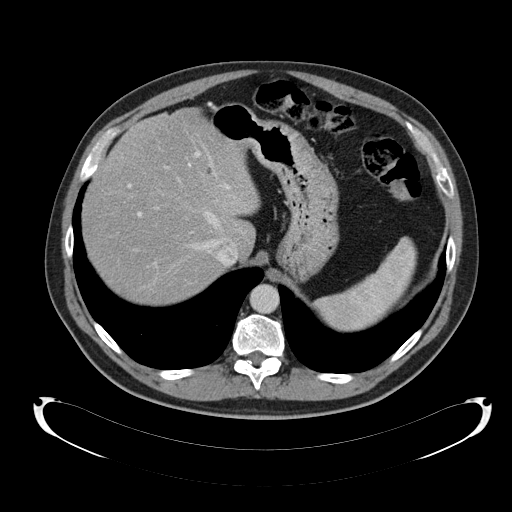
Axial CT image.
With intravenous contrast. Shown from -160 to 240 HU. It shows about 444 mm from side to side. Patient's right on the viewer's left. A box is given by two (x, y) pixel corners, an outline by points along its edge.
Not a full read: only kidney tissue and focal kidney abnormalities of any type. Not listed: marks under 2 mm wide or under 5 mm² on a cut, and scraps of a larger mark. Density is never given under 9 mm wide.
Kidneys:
No kidney is on this slice, which lies roughly 5 cm above the level of the kidneys.